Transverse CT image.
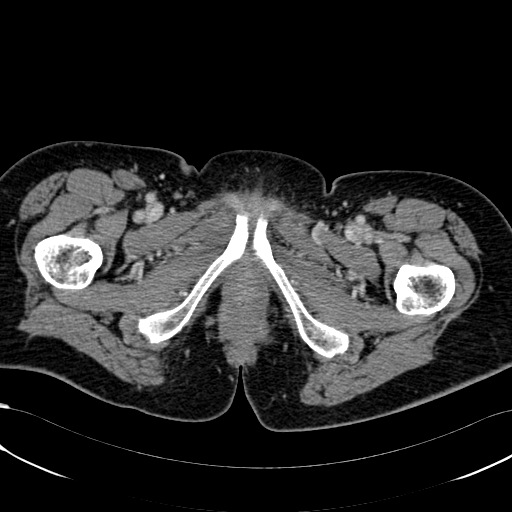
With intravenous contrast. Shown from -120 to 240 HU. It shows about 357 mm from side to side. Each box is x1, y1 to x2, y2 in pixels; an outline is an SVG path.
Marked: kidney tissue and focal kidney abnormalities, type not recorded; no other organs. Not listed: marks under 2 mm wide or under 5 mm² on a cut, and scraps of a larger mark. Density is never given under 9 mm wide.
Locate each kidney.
The slice lies below the level of the kidneys, by roughly 18 cm; no kidney tissue is cut.
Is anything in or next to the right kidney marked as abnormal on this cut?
No.
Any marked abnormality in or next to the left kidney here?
No.